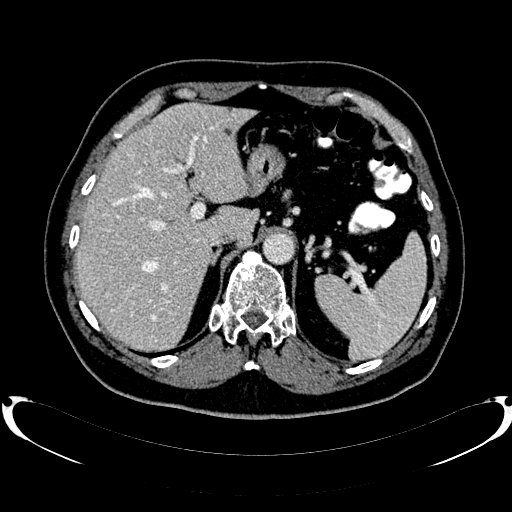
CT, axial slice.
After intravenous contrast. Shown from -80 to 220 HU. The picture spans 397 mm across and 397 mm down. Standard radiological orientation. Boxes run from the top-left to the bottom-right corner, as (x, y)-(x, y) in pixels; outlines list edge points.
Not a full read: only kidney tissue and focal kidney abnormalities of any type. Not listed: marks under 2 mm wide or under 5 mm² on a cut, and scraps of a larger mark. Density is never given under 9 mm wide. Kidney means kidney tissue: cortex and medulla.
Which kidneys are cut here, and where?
No kidney is on this slice, which lies less than 3 cm above the level of the kidneys.
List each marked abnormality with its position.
None.